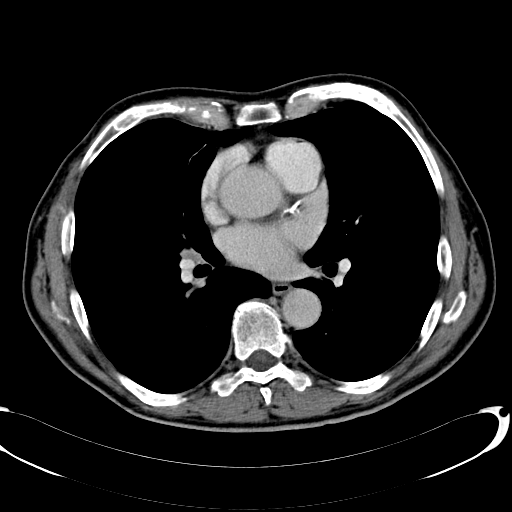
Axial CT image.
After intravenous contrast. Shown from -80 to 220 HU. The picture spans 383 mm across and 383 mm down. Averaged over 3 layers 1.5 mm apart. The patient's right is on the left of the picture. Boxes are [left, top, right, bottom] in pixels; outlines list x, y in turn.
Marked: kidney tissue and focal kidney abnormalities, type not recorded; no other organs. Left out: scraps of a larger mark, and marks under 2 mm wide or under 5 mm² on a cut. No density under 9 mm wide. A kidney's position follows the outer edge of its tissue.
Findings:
No kidney is on this slice, which lies about 14 cm above the level of the kidneys.